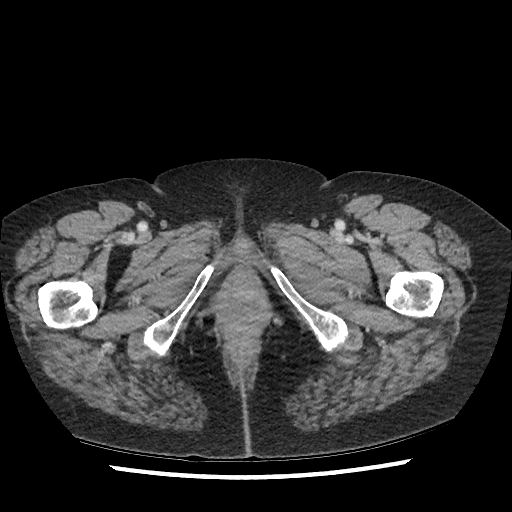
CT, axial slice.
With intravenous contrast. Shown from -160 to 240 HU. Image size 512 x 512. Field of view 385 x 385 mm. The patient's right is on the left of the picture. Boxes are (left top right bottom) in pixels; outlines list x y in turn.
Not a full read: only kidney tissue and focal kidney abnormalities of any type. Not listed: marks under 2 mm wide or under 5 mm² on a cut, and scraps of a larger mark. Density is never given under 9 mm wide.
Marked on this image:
The slice lies below the level of the kidneys, by about 24 cm; no kidney tissue is cut.